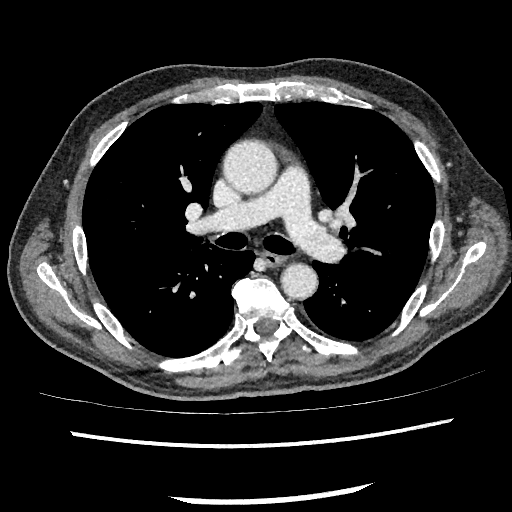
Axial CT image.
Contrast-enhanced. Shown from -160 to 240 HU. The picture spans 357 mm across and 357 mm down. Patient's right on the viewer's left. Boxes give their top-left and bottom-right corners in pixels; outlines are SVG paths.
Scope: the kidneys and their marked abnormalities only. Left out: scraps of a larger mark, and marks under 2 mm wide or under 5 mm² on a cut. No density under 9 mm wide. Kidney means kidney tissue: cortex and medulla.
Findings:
This slice is roughly 15 cm above the level of the kidneys and shows no kidney.